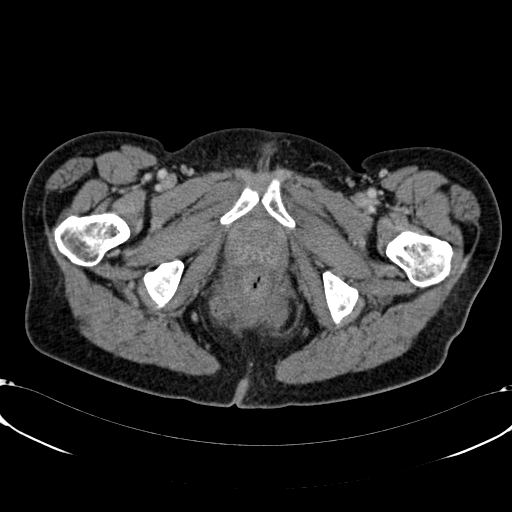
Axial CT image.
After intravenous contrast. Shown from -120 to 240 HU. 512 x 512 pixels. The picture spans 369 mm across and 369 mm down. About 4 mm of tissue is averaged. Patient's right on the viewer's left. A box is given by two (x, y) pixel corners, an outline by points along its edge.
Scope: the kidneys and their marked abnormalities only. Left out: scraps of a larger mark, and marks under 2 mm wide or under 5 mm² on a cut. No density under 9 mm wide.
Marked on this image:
This slice is roughly 20 cm below the level of the kidneys and shows no kidney.